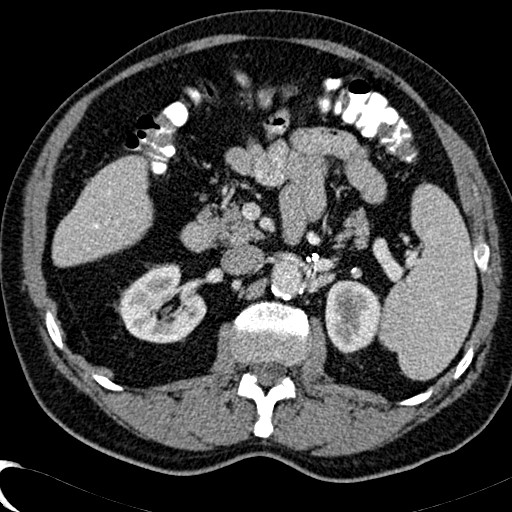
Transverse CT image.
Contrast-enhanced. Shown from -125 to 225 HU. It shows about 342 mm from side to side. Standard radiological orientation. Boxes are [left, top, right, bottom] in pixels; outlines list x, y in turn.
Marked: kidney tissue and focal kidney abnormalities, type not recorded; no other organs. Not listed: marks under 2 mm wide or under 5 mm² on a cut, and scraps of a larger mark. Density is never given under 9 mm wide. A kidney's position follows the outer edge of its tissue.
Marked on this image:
Right kidney tissue: [118, 263, 209, 345]. Left kidney tissue: [323, 279, 382, 354], at the level of its upper third.
No focal abnormality is recorded in either kidney on this cut.